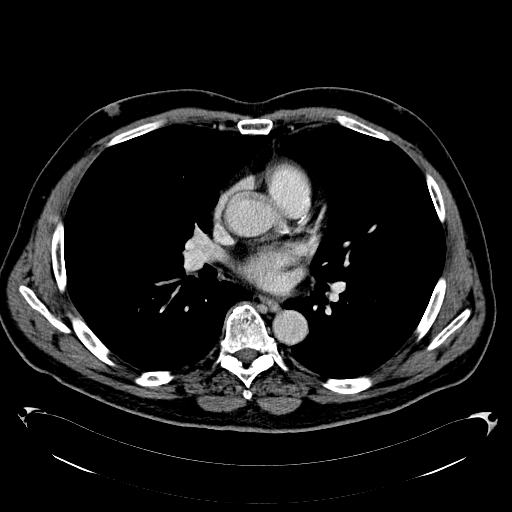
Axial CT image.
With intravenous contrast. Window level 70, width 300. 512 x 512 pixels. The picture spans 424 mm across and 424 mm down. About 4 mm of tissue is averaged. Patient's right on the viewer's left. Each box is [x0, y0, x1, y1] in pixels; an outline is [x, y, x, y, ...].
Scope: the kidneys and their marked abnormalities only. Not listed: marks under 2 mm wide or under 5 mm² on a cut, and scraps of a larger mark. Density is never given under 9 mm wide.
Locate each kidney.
This slice is roughly 14 cm above the level of the kidney and shows no kidney.
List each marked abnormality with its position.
None.